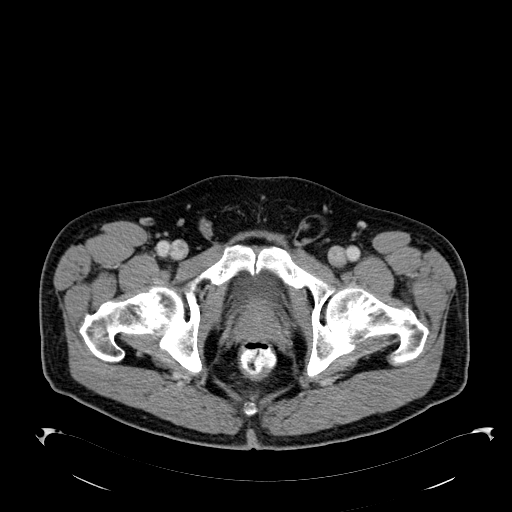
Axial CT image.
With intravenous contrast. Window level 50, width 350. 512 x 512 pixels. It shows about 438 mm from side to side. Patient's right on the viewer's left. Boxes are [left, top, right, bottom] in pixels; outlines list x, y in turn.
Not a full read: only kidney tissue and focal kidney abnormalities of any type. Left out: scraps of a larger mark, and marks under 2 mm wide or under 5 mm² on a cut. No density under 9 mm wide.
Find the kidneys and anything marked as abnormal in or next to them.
This slice is roughly 18 cm below the level of the kidneys and shows no kidney.